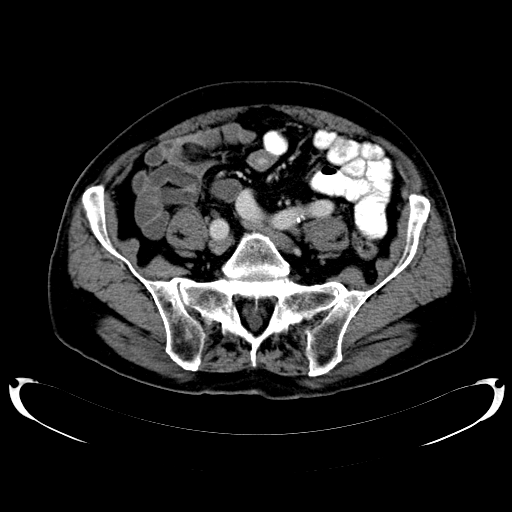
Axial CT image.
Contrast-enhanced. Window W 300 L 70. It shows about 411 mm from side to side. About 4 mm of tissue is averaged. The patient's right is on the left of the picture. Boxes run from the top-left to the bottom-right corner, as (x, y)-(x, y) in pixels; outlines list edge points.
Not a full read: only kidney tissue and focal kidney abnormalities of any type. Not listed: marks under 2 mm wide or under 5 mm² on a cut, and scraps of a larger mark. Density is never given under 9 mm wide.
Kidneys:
This slice is roughly 5 cm below the level of the kidneys and shows no kidney.